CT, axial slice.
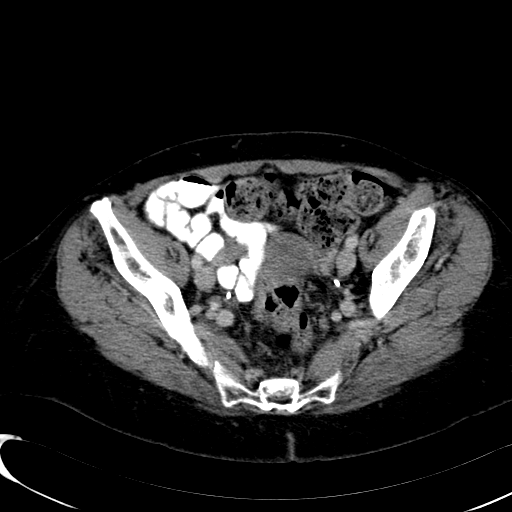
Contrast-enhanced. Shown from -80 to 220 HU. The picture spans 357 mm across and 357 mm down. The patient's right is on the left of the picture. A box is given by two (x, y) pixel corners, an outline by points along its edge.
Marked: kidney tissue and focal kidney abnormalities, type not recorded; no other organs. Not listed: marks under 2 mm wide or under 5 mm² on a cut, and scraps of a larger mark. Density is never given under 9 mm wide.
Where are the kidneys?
No kidney is on this slice, which lies roughly 12 cm below the level of the kidneys.
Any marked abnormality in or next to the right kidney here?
No.
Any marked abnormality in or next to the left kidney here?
No.